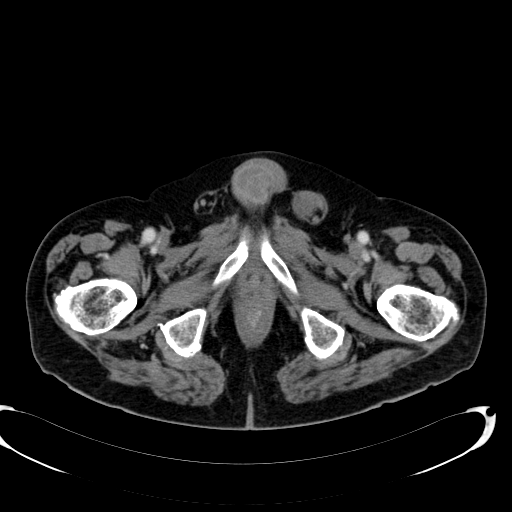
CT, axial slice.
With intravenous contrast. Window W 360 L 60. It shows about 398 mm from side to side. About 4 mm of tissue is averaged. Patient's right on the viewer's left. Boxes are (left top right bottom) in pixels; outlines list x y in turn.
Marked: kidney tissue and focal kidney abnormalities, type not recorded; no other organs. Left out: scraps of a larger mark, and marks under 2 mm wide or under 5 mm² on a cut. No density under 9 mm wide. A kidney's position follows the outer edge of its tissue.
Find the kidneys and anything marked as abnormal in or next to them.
This slice is roughly 23 cm below the level of the kidneys and shows no kidney.